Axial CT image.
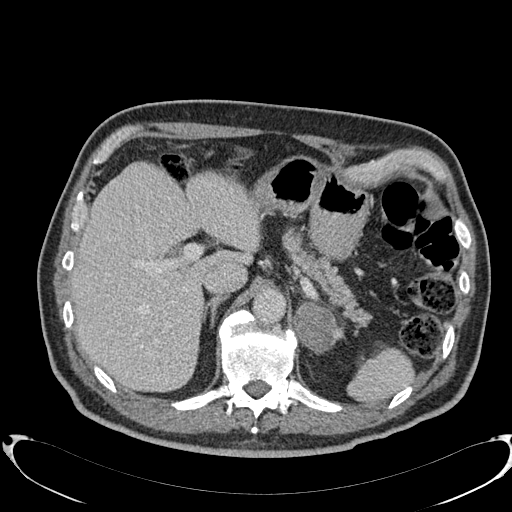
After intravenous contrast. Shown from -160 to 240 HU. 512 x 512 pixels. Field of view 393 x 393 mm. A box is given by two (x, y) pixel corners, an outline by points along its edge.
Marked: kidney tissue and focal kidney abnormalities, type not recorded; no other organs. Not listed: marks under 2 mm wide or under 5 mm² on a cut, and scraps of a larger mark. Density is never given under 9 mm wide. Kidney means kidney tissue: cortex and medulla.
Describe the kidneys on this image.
This slice is less than 3 cm above the level of the kidneys and shows no kidney.